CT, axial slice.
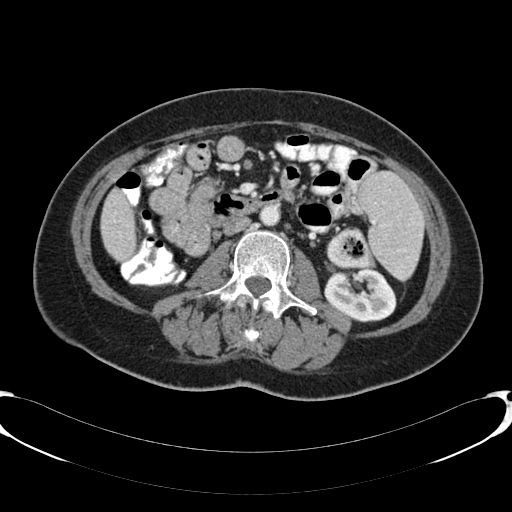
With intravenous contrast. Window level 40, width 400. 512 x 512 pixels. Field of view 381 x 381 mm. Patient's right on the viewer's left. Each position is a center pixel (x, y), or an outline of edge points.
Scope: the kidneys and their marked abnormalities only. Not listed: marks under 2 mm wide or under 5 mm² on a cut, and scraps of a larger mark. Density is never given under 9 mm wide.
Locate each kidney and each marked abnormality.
No right kidney on this image. Left kidney tissue: outline (361, 270) (373, 270) (376, 271) (376, 273) (381, 274) (387, 280) (395, 294) (395, 308) (388, 316) (383, 319) (375, 321) (360, 321) (354, 319) (334, 307) (326, 297) (325, 290) (329, 278) (334, 275) (343, 274) (345, 275) (348, 281) (348, 292) (357, 297) (364, 297) (368, 299) (371, 298) (374, 294) (374, 292) (366, 280) (360, 275).
No abnormality is recorded in the left kidney on this cut.